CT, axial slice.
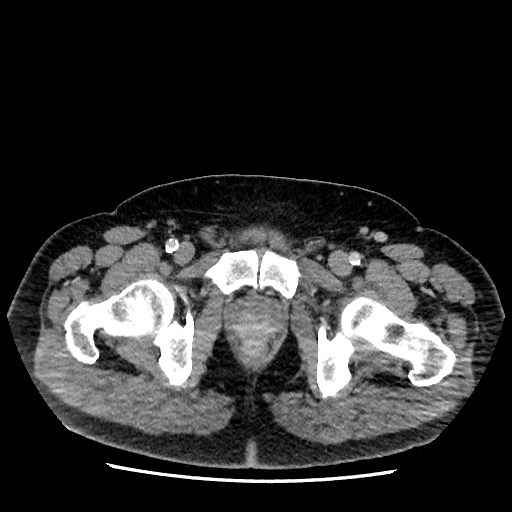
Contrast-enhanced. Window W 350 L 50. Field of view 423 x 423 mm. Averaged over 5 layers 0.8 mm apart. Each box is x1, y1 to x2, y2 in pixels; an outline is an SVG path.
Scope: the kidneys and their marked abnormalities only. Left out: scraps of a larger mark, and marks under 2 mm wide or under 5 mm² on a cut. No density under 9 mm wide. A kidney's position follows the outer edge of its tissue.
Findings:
The slice lies below the level of the kidneys, by about 16 cm; no kidney tissue is cut.